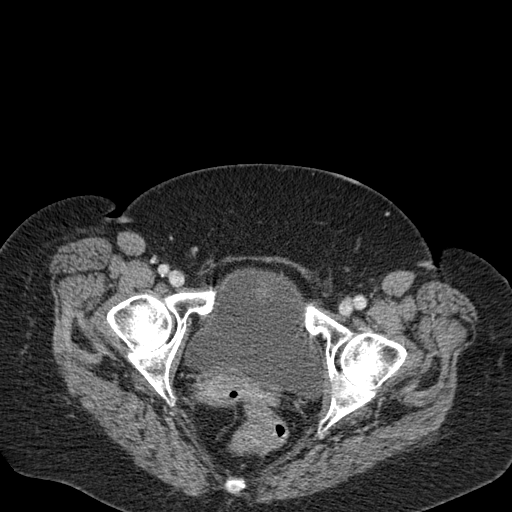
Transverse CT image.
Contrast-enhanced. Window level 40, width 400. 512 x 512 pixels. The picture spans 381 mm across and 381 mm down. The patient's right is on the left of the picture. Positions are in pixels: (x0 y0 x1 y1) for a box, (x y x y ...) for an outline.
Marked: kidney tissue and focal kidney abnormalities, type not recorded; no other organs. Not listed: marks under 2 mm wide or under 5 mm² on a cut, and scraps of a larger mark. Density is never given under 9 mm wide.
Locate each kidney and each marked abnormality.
This slice is roughly 16 cm below the level of the kidneys and shows no kidney.